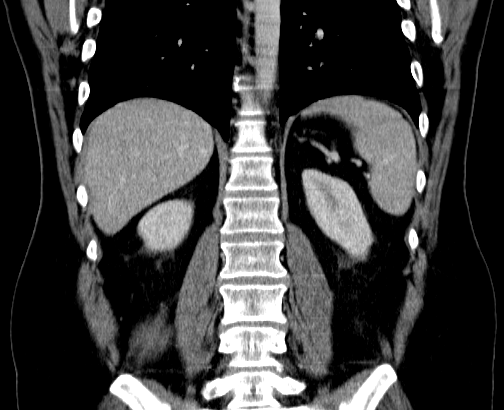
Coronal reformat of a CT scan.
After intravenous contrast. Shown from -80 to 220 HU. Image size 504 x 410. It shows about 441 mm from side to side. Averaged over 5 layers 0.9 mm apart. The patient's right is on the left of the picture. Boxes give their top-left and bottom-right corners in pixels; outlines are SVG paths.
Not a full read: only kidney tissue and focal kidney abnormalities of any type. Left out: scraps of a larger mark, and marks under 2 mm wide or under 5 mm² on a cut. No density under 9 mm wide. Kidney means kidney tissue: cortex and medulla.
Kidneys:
Right kidney x1=136 y1=198 x2=194 y2=254. Left kidney tissue: x1=300 y1=166 x2=373 y2=258.
No focal lesion is recorded in either kidney on this cut.